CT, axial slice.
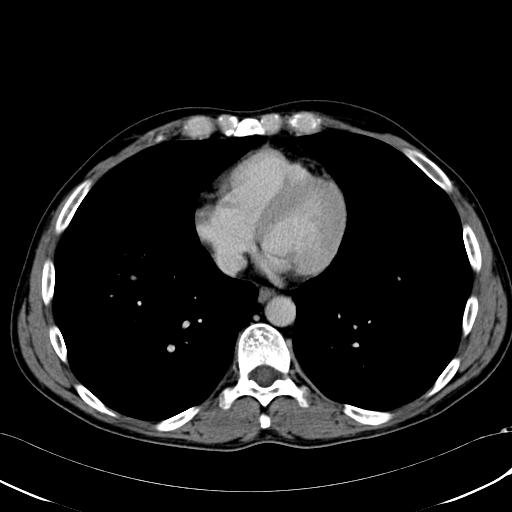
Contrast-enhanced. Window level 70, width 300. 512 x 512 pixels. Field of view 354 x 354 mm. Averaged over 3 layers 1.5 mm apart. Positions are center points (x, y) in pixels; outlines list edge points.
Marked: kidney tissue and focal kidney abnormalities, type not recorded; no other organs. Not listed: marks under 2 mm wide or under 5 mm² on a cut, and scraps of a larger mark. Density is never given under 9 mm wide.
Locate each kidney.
No kidney is on this slice, which lies about 10 cm above the level of the kidneys.
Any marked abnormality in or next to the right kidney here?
No.
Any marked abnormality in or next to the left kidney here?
No.